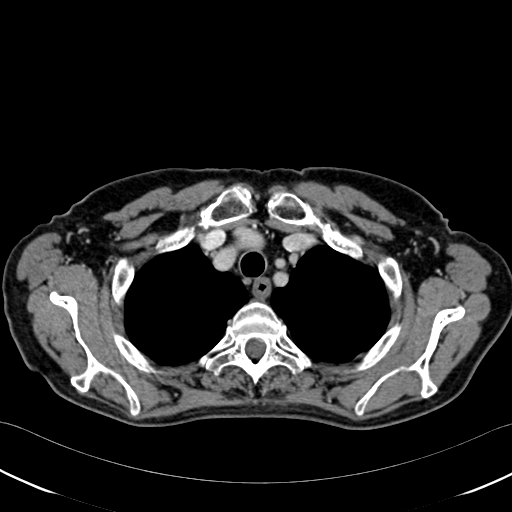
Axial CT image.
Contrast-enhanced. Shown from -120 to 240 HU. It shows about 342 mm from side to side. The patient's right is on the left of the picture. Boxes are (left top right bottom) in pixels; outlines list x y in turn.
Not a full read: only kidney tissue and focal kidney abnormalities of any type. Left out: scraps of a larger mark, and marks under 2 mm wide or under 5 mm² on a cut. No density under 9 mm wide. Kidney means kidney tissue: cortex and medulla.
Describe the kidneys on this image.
No kidney is on this slice, which lies about 23 cm above the level of the kidneys.